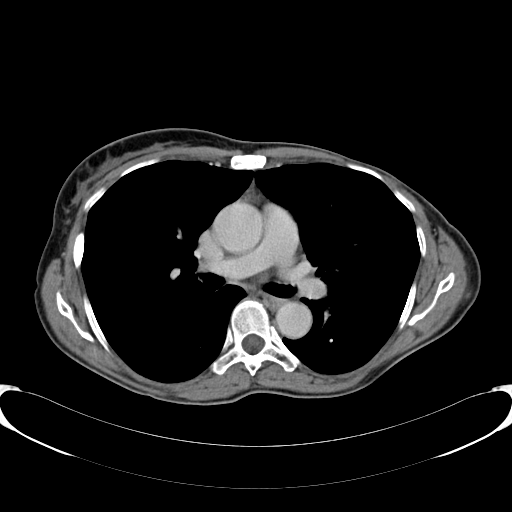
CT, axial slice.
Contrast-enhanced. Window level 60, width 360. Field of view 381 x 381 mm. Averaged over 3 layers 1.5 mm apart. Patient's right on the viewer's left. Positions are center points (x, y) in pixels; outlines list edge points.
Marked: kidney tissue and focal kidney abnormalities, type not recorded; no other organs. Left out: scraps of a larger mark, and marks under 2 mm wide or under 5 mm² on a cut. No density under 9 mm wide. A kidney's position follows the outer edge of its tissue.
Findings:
This slice is roughly 13 cm above the level of the kidneys and shows no kidney.